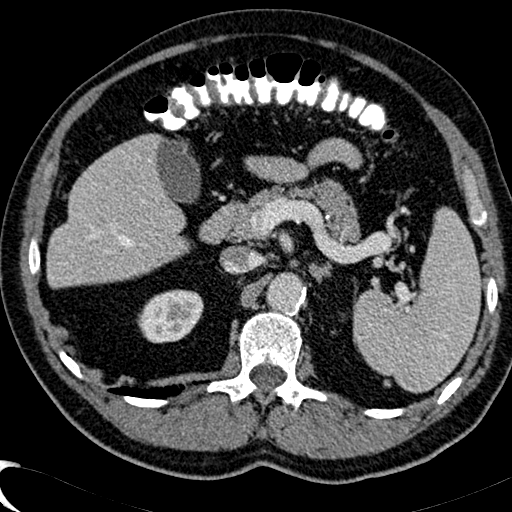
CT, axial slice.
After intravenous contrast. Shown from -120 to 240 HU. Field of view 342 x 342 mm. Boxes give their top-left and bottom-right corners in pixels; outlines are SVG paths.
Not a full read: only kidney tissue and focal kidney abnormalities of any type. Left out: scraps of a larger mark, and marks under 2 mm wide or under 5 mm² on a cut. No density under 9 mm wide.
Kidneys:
The right renal parenchyma is at x1=137 y1=288 x2=206 y2=345, cut through its upper third. This cut lies at the very end of the left kidney.
No focal abnormality is marked in the right kidney on this image.